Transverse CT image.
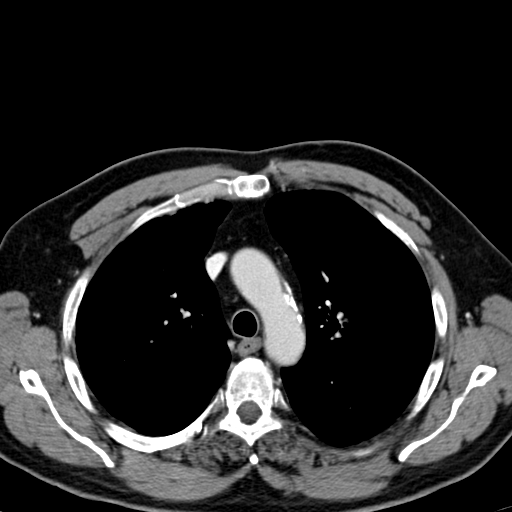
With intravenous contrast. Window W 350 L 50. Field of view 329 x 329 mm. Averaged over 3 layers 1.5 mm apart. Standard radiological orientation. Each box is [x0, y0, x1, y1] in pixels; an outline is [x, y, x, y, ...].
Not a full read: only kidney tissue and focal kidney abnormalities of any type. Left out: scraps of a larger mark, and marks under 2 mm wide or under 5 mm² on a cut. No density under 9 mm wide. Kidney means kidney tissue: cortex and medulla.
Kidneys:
No kidney is on this slice, which lies roughly 16 cm above the level of the kidneys.